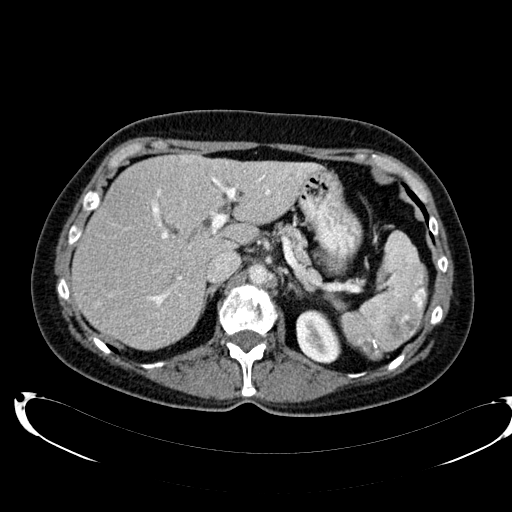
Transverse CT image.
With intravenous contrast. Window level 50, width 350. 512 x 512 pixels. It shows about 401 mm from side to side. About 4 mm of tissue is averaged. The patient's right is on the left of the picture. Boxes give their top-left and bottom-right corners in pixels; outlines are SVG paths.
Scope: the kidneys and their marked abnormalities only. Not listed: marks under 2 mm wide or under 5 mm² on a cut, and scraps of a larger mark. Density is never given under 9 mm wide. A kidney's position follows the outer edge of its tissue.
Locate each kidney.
The right kidney is not seen on this cut. Left kidney tissue: x1=294 y1=311 x2=341 y2=364; the slice crosses its upper third.
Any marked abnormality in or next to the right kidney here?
No.
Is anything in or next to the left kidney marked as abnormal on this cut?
No. No focal abnormality is marked in the left kidney on this image.